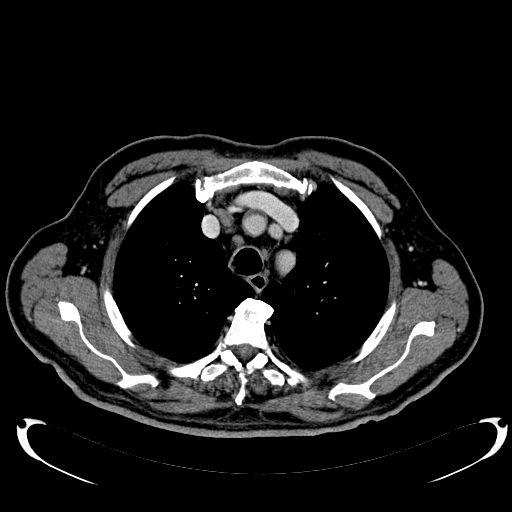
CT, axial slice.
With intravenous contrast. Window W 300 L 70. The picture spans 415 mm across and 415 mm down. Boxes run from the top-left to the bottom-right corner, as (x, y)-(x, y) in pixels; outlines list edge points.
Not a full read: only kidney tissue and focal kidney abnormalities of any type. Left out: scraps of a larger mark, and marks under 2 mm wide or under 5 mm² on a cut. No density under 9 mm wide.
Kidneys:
The slice lies above the level of the kidneys, by about 25 cm; no kidney tissue is cut.